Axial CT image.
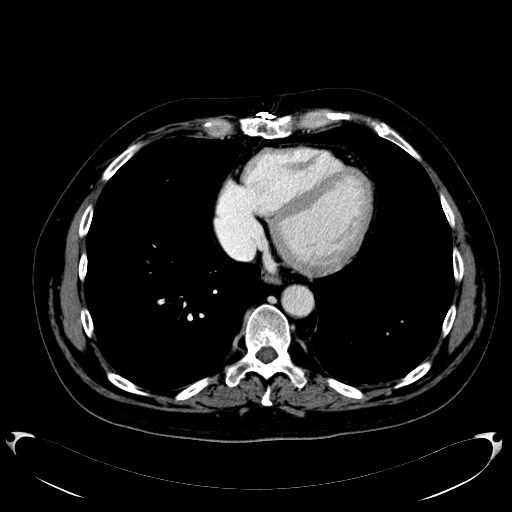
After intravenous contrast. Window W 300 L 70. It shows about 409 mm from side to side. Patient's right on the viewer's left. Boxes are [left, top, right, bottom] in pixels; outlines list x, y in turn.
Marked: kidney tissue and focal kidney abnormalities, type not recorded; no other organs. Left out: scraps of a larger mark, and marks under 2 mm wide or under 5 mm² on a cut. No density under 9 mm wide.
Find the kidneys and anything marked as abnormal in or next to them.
The slice lies above the level of the kidneys, by about 5 cm; no kidney tissue is cut.